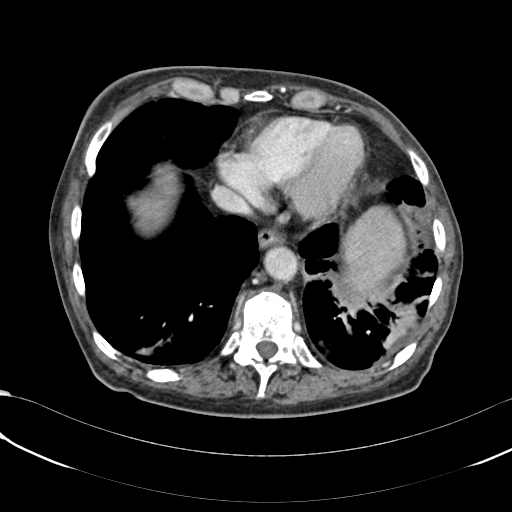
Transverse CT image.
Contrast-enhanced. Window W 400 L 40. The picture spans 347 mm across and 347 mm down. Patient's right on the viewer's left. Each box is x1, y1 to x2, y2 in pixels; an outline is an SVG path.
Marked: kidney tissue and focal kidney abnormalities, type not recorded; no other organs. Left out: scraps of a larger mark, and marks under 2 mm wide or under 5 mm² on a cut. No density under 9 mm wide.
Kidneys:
This slice is about 4 cm above the level of the kidneys and shows no kidney.